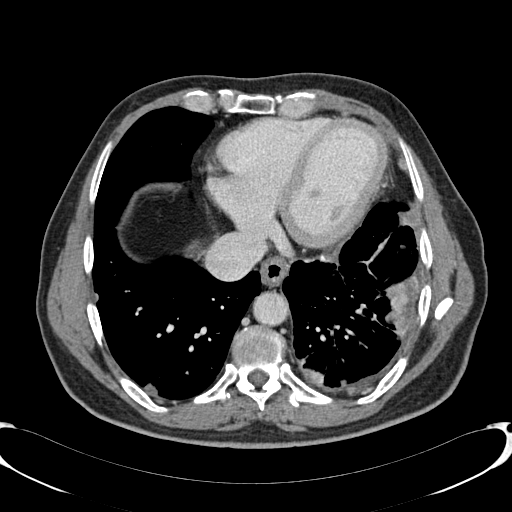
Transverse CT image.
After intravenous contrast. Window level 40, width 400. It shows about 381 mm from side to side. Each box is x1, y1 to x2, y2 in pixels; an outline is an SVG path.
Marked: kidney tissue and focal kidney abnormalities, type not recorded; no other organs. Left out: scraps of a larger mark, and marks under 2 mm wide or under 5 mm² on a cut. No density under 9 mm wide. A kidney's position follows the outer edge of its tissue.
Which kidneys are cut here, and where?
This slice is about 9 cm above the level of the kidneys and shows no kidney.
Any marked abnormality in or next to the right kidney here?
No.
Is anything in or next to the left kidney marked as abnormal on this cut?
No.